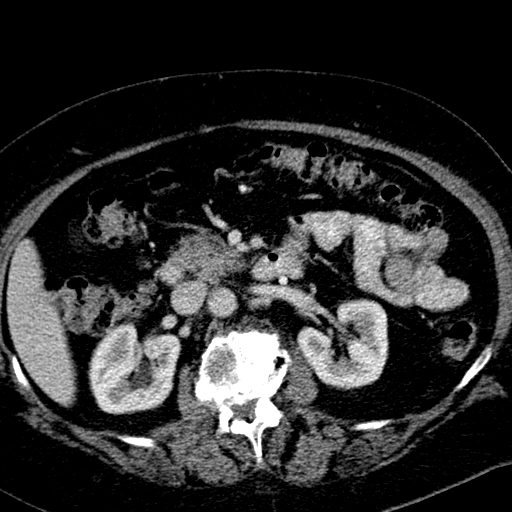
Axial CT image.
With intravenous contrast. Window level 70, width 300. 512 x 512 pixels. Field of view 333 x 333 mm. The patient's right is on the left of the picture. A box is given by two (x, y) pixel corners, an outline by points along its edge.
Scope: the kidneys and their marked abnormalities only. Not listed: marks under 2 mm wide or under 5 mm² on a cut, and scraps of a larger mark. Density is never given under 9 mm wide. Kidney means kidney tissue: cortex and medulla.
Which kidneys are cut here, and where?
Right kidney tissue: (87, 322)-(182, 416). Left kidney (296, 298)-(391, 391).
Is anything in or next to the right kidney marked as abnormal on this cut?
No. The right kidney shows no marked abnormality here.
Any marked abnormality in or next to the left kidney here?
No. The left kidney shows no marked abnormality here.